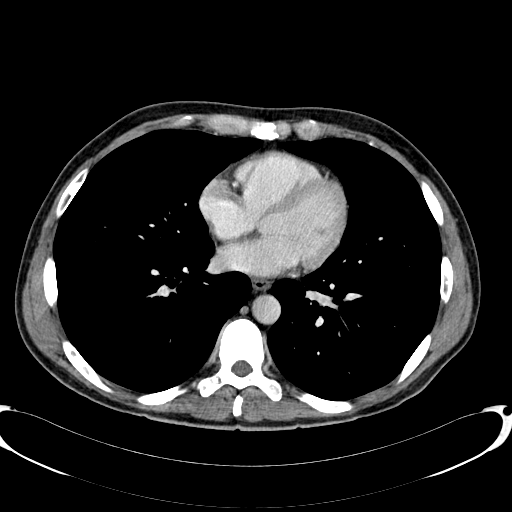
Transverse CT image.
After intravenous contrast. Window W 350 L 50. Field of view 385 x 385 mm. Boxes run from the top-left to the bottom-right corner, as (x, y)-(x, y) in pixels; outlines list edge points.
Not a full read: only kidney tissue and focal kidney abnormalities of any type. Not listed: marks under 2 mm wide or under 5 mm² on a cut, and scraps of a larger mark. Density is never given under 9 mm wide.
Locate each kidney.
No kidney is on this slice, which lies roughly 12 cm above the level of the kidneys.
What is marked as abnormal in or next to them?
None.